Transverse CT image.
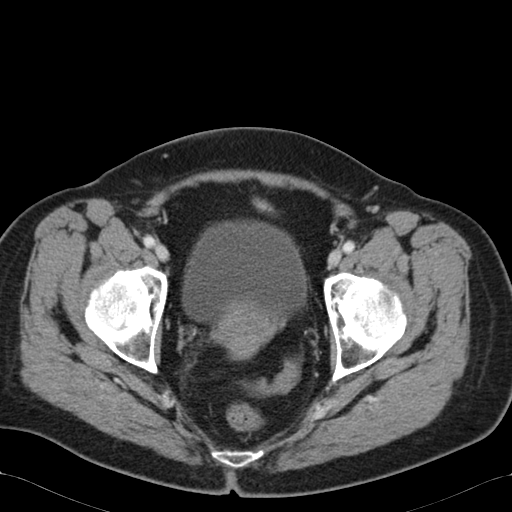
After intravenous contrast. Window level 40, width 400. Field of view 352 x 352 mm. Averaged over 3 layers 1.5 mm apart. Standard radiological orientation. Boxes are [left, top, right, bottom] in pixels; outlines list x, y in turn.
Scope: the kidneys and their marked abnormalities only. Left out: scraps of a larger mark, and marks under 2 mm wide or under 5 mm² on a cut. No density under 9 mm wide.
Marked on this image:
No kidney is on this slice, which lies about 14 cm below the level of the kidney.